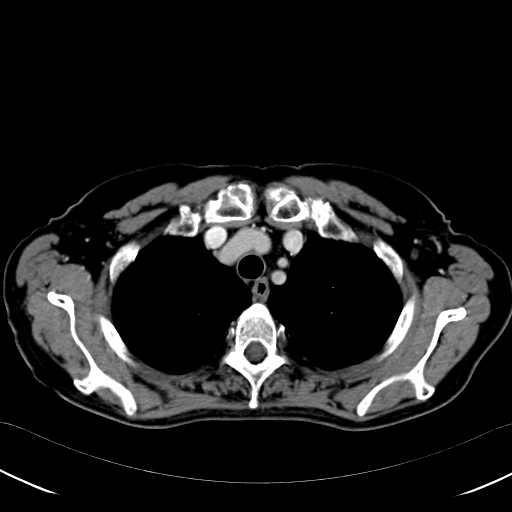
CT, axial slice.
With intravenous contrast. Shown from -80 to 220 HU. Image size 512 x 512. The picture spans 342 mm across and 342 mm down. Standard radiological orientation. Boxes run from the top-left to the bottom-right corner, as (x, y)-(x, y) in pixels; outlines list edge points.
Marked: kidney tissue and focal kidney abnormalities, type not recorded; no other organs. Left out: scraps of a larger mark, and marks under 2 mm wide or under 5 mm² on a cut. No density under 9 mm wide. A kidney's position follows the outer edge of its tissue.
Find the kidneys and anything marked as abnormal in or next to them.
No kidney is on this slice, which lies about 23 cm above the level of the kidneys.